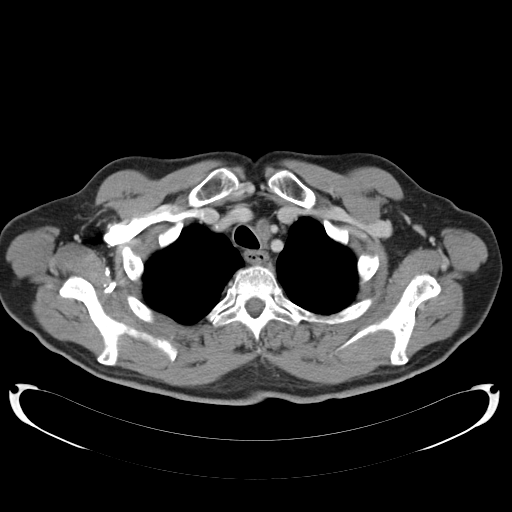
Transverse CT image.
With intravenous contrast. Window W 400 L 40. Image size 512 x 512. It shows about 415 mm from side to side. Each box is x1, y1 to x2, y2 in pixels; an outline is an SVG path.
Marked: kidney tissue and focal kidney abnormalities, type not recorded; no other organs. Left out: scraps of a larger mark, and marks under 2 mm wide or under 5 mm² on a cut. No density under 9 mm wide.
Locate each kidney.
The slice lies above the level of the kidneys, by roughly 22 cm; no kidney tissue is cut.
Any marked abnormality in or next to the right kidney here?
No.
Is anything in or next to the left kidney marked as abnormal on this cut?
No.